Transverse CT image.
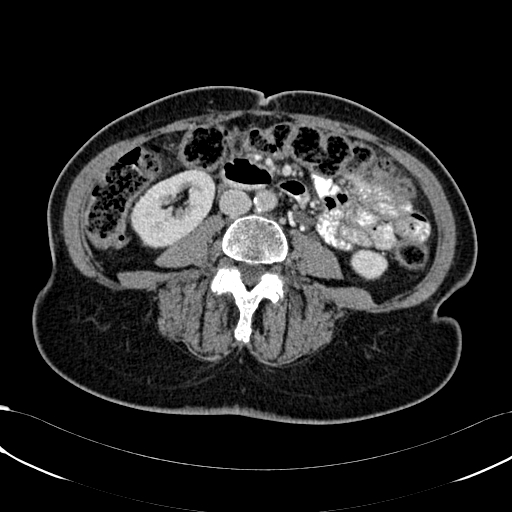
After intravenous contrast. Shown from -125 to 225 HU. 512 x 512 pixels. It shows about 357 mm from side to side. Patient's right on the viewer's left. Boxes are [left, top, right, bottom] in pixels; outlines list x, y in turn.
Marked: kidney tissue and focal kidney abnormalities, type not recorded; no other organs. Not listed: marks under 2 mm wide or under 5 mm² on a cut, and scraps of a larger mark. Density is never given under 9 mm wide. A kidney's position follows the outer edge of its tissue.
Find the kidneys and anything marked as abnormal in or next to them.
Right kidney tissue: [129, 169, 217, 250]. Left kidney [349, 249, 389, 282], cut through its lower pole.
The left kidney shows no marked abnormality here.